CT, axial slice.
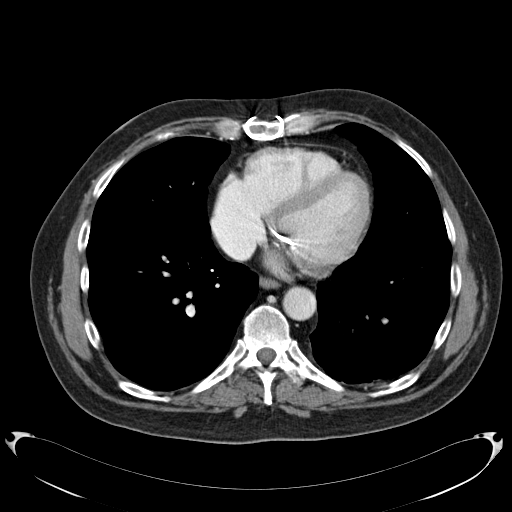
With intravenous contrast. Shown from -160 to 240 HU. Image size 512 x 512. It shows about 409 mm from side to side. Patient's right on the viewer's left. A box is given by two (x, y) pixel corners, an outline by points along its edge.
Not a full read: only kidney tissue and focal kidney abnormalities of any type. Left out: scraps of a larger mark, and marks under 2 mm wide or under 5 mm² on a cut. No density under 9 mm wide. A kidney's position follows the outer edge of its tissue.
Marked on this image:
No kidney is on this slice, which lies roughly 6 cm above the level of the kidneys.